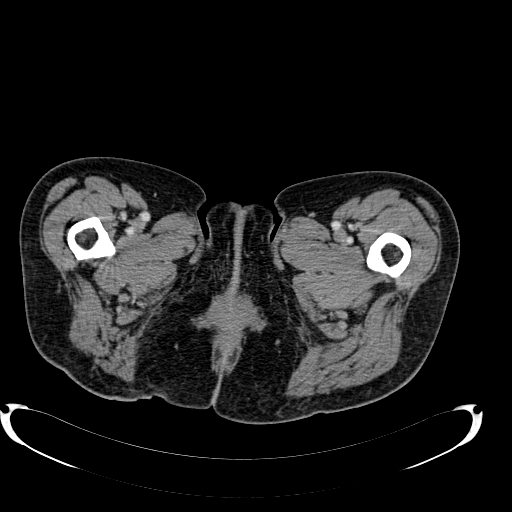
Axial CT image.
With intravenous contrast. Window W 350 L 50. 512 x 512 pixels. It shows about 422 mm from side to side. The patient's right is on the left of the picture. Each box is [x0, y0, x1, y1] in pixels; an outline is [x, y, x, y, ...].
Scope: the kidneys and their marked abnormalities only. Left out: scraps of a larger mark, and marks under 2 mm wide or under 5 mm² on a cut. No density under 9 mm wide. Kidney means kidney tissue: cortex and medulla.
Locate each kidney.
No kidney is on this slice, which lies about 26 cm below the level of the kidneys.
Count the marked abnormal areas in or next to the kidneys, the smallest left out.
None.